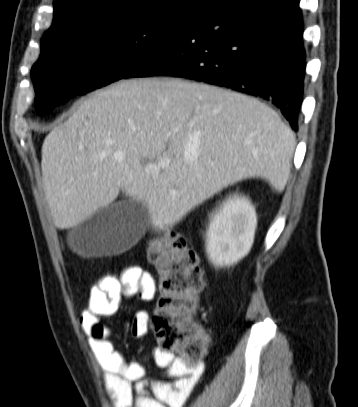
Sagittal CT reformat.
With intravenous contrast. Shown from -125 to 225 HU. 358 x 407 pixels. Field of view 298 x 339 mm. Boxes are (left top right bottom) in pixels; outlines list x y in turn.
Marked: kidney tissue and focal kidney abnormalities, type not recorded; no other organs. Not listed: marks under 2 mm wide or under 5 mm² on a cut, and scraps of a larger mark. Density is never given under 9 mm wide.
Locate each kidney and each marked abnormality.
Right kidney (203 193 259 268).
The right kidney shows no marked abnormality here.